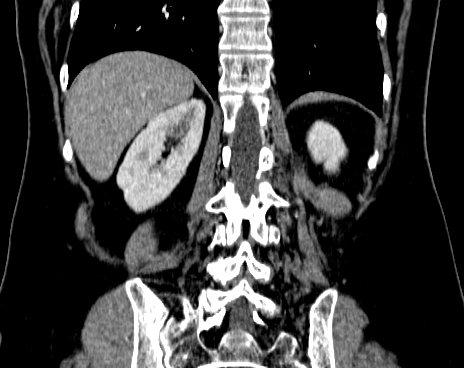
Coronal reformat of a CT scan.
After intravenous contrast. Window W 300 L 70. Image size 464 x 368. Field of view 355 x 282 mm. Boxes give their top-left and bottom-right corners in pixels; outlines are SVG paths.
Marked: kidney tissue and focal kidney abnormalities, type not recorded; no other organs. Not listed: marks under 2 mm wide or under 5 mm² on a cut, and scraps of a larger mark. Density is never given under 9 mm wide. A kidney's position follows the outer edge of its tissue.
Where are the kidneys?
The right renal parenchyma is at x1=115 y1=96 x2=208 y2=216. The left renal parenchyma is at x1=305 y1=119 x2=351 y2=176.
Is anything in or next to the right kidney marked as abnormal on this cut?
No. The right kidney shows no marked abnormality here.
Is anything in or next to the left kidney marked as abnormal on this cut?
No. The left kidney shows no marked abnormality here.